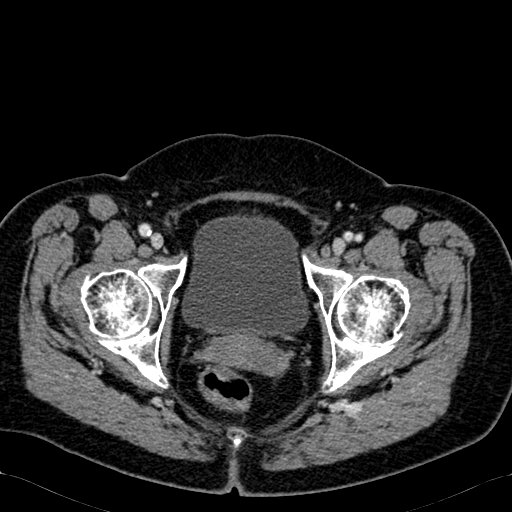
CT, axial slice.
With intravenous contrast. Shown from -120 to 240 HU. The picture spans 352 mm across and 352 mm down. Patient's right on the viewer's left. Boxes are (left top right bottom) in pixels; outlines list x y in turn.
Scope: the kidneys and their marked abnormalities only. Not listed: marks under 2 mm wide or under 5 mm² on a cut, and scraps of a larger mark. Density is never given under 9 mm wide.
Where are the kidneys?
This slice is about 16 cm below the level of the kidney and shows no kidney.
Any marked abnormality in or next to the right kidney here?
No.
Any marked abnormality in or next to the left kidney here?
No.